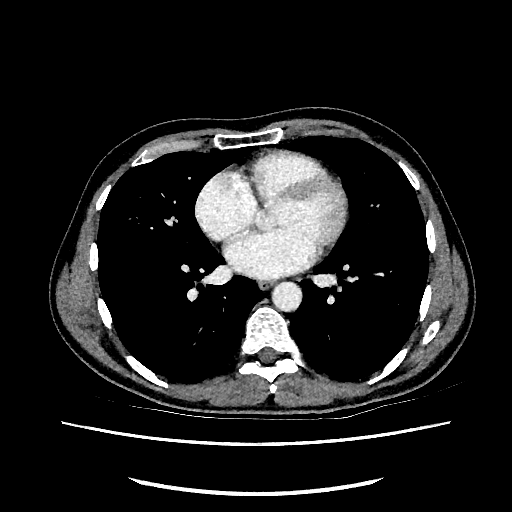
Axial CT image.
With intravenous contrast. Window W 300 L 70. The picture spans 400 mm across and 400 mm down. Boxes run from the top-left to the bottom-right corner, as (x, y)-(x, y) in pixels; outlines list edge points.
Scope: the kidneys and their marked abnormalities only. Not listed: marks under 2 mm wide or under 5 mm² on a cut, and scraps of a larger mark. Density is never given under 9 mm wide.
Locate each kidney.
No kidney is on this slice, which lies roughly 12 cm above the level of the kidneys.
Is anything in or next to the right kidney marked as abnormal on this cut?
No.
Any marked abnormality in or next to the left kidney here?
No.